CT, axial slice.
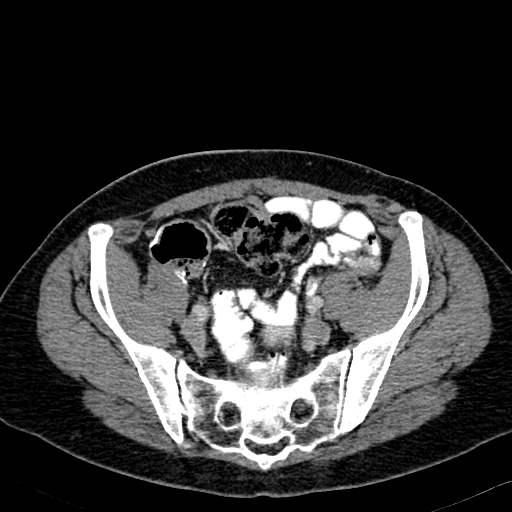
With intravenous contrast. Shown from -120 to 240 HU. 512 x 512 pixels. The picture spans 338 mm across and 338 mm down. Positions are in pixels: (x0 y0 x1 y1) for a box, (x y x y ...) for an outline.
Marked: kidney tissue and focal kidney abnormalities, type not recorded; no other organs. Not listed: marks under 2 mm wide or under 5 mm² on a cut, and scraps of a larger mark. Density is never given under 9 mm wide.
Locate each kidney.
The slice lies below the level of the kidneys, by roughly 8 cm; no kidney tissue is cut.
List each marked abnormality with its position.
None.